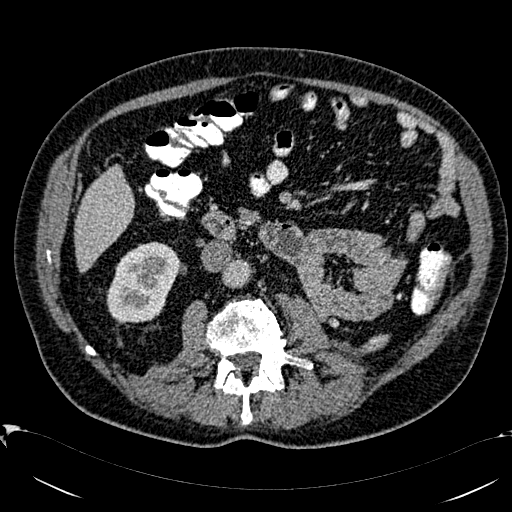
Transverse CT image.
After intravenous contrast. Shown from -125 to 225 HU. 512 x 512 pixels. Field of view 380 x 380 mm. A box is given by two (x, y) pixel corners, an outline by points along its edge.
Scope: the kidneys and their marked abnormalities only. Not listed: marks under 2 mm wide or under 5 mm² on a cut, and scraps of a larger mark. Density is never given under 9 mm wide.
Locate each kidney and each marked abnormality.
Right kidney (106, 241)-(181, 324); the slice crosses its lower third. There is no left kidney.
The right kidney shows no marked focal lesion here.